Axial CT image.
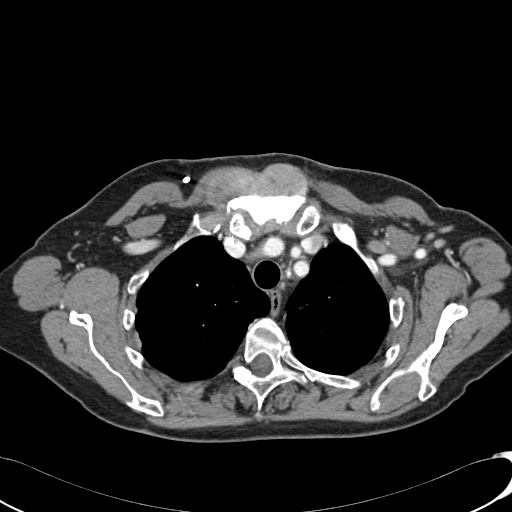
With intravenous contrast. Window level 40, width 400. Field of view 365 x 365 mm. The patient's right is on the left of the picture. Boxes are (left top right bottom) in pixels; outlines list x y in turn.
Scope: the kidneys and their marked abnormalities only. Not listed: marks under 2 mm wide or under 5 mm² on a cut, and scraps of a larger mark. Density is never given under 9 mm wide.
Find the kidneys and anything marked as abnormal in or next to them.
This slice is roughly 19 cm above the level of the kidneys and shows no kidney.